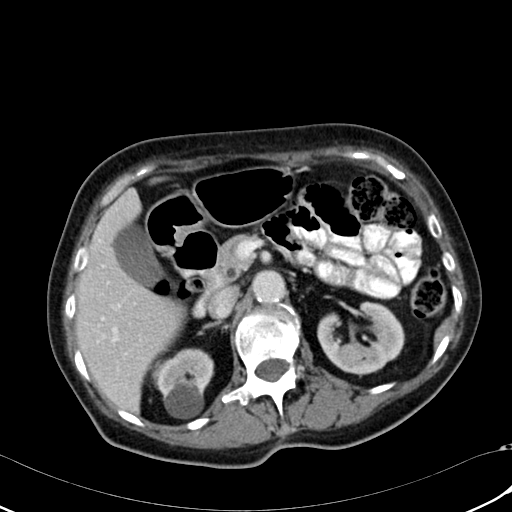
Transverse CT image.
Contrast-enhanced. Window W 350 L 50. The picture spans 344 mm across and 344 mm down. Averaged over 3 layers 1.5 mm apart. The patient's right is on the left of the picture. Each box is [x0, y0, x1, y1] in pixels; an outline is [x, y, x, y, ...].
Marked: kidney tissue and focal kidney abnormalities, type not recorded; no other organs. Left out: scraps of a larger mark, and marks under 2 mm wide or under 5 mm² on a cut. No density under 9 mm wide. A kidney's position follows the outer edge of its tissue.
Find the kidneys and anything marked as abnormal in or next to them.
Right kidney tissue: outline [188, 350, 197, 350, 203, 352, 209, 357, 213, 364, 213, 374, 203, 391, 203, 395, 199, 394, 195, 386, 190, 387, 186, 384, 177, 384, 167, 397, 154, 383, 154, 374, 156, 367, 162, 359, 174, 356, 183, 351]; the slice crosses its upper third. Left kidney tissue: outline [365, 302, 372, 302, 373, 304, 383, 305, 396, 317, 400, 325, 402, 326, 403, 345, 402, 350, 399, 352, 396, 359, 386, 363, 383, 368, 379, 369, 378, 371, 372, 372, 371, 374, 359, 375, 353, 374, 352, 372, 342, 371, 326, 356, 323, 349, 321, 348, 319, 339, 317, 338, 317, 324, 319, 323, 321, 317, 329, 313, 336, 313, 341, 319, 341, 323, 337, 324, 333, 328, 333, 337, 336, 339, 336, 341, 342, 345, 355, 344, 356, 342, 359, 342, 364, 347, 368, 347, 372, 342, 375, 341, 375, 334, 372, 332, 372, 322, 366, 319, 363, 316, 362, 312, 360, 311, 360, 305, 364, 304].
Abnormality of the right kidney, posterior part, 28 mm, at [162, 383, 206, 419]; attenuation near 10 HU, near water density, hypodense to the adjacent parenchyma (95 HU). Left renal abnormality, at [370, 356, 377, 361]; only its edge is cut here.